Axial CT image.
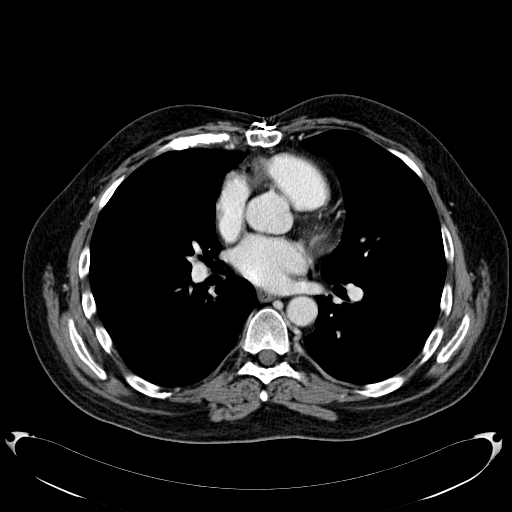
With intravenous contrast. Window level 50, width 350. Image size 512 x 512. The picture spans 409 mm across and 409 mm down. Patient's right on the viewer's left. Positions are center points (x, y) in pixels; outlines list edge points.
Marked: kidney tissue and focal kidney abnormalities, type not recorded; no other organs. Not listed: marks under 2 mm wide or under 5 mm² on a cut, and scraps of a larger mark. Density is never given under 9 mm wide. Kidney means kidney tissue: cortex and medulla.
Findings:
The slice lies above the level of the kidneys, by about 10 cm; no kidney tissue is cut.